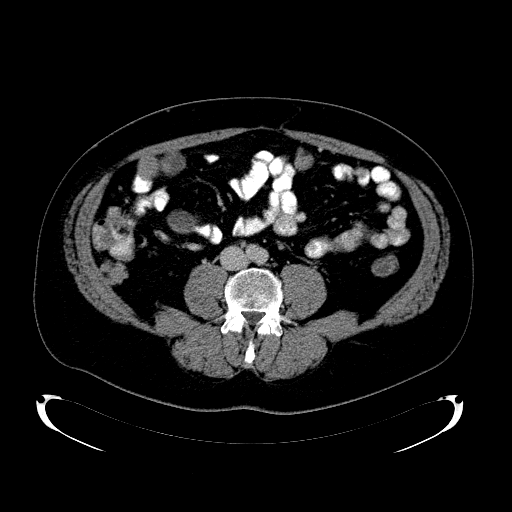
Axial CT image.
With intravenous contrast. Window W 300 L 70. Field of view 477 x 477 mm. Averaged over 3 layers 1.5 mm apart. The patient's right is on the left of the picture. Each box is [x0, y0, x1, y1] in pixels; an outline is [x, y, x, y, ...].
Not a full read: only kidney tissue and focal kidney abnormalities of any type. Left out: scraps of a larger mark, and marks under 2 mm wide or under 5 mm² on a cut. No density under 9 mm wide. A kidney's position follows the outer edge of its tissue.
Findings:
The slice lies below the level of the kidneys, by roughly 3 cm; no kidney tissue is cut.